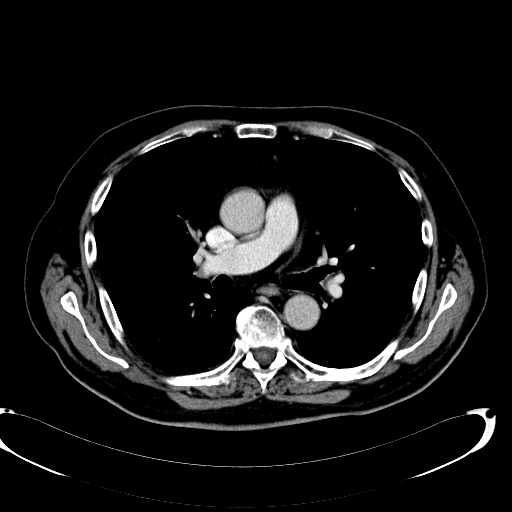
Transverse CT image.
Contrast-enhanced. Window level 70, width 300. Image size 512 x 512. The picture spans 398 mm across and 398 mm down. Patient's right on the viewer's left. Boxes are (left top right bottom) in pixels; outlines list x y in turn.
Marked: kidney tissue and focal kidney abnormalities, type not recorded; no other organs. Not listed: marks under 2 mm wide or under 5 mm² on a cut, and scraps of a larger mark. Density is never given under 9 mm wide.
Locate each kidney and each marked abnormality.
This slice is roughly 15 cm above the level of the kidneys and shows no kidney.